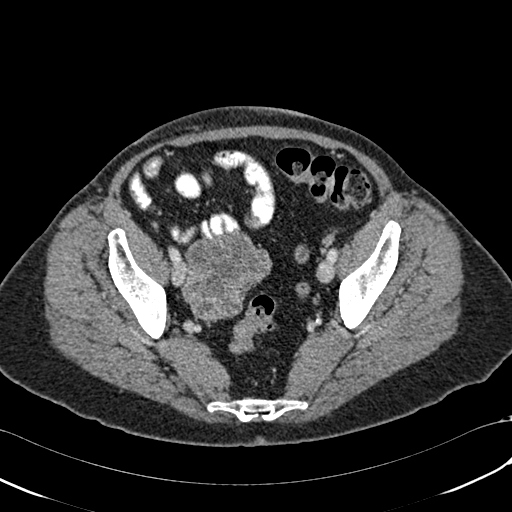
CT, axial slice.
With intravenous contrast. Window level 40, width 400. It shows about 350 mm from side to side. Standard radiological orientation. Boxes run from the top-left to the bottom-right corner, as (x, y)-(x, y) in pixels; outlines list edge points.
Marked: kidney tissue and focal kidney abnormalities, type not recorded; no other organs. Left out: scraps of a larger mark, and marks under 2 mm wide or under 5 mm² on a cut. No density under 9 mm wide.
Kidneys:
No kidney is on this slice, which lies roughly 11 cm below the level of the kidneys.